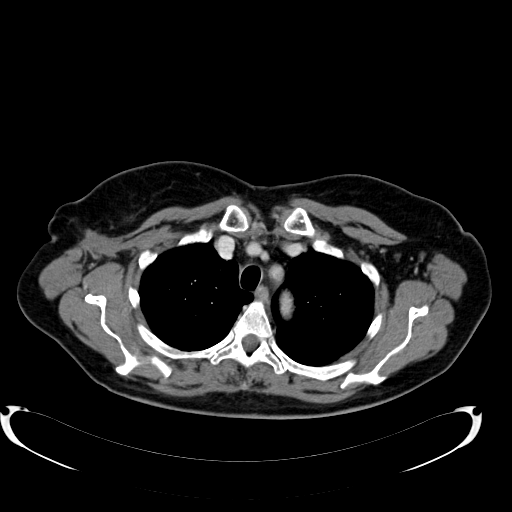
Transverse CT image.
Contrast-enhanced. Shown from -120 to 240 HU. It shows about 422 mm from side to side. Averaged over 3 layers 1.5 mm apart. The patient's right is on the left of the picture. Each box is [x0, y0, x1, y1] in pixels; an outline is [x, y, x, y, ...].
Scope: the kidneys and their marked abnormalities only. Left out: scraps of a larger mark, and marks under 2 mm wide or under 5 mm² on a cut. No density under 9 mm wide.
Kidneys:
This slice is roughly 19 cm above the level of the kidneys and shows no kidney.